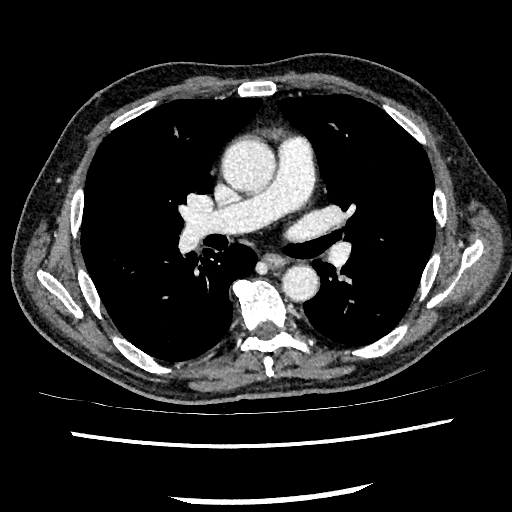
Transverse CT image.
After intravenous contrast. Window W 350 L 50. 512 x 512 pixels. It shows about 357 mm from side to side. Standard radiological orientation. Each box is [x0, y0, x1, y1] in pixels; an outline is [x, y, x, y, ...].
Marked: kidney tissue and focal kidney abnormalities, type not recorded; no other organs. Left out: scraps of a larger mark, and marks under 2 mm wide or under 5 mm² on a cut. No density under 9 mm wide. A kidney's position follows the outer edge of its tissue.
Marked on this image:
This slice is about 13 cm above the level of the kidneys and shows no kidney.